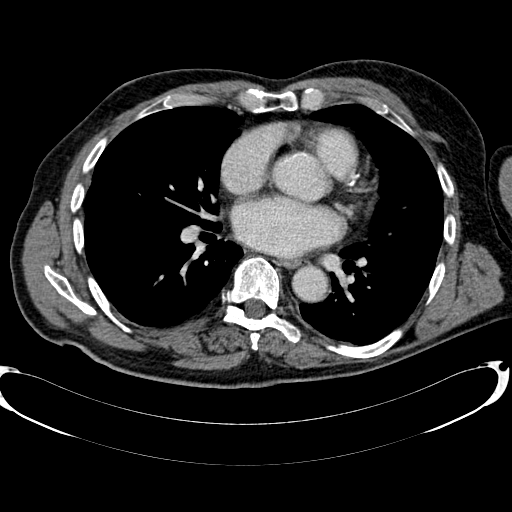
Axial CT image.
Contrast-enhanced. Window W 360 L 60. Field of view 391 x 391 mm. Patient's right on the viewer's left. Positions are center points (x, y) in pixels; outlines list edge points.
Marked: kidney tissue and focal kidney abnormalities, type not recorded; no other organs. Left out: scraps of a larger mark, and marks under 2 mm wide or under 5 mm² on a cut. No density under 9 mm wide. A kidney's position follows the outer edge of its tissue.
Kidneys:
No kidney is on this slice, which lies roughly 13 cm above the level of the kidneys.